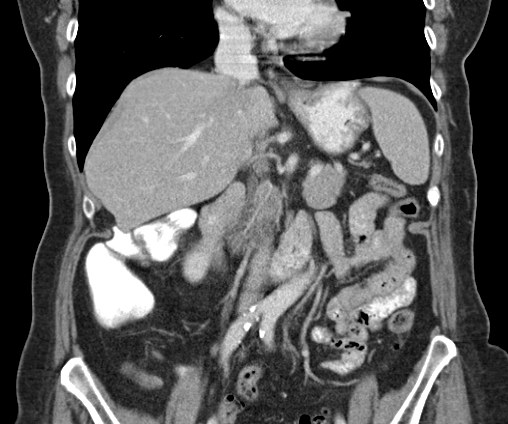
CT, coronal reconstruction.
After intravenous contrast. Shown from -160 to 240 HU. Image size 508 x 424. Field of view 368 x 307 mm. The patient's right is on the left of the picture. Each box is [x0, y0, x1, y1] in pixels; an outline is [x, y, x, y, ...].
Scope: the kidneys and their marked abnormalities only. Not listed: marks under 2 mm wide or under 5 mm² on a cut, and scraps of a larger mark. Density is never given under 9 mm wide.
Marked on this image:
Right kidney [182, 239, 212, 284]. The left kidney is not seen on this cut.
No lesion is recorded in the right kidney on this cut.